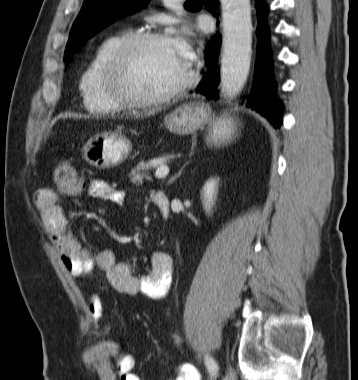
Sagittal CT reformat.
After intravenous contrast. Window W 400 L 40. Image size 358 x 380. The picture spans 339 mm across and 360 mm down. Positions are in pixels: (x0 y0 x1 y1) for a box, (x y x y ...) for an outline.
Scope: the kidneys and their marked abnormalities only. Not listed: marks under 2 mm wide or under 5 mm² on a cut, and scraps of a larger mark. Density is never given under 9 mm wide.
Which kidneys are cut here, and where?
Left kidney tissue: (201 177 219 213).
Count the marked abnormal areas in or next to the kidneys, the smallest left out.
None.
The left kidney shows no marked focal abnormality here.